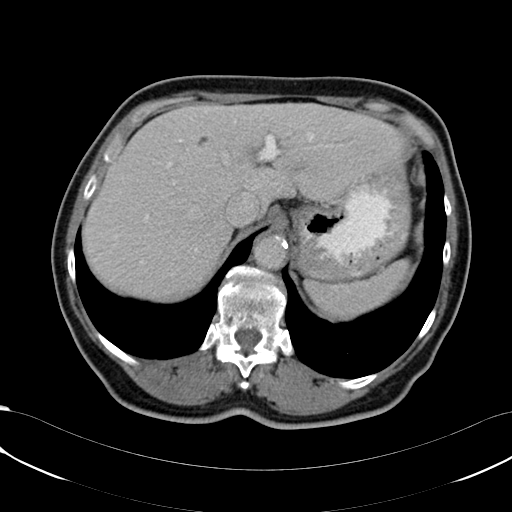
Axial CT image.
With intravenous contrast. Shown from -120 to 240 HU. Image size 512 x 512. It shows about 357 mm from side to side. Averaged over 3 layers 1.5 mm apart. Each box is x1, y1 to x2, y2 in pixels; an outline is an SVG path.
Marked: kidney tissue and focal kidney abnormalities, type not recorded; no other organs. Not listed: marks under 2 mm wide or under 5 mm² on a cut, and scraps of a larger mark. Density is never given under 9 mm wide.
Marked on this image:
The slice lies above the level of the kidneys, by about 4 cm; no kidney tissue is cut.